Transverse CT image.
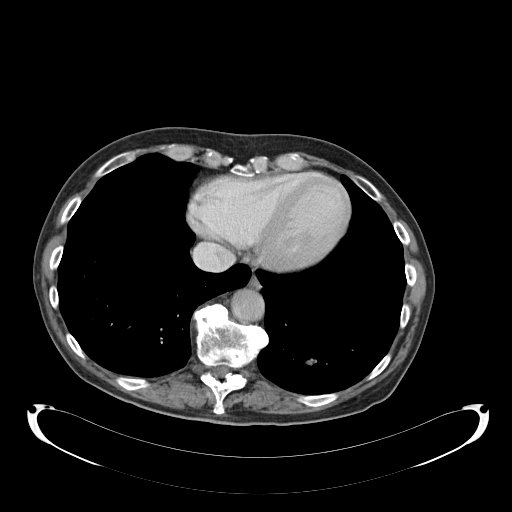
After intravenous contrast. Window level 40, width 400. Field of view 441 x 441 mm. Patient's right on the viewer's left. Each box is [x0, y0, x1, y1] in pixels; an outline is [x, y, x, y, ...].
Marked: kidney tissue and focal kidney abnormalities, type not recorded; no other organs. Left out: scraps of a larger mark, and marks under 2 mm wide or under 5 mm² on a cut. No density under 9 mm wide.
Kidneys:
The slice lies above the level of the kidneys, by about 4 cm; no kidney tissue is cut.